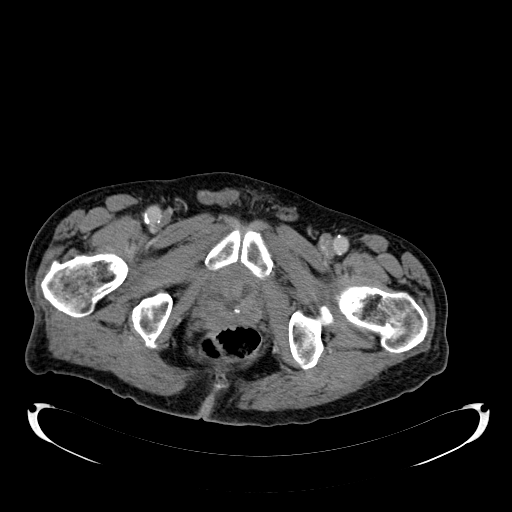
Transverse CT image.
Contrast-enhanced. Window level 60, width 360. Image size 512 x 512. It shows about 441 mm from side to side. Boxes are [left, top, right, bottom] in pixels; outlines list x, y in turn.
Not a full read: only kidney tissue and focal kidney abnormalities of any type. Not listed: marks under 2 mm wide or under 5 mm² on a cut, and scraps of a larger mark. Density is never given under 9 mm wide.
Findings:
The slice lies below the level of the kidneys, by roughly 16 cm; no kidney tissue is cut.